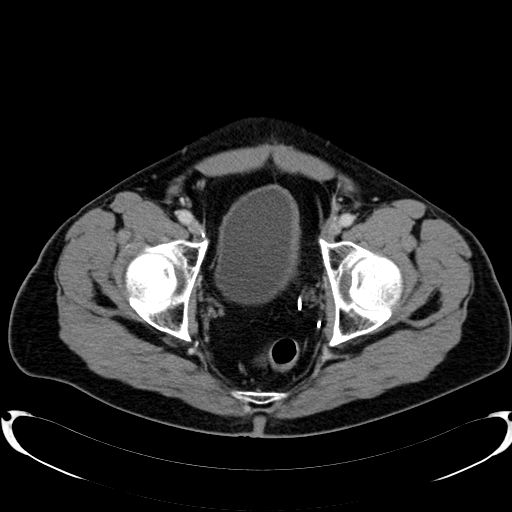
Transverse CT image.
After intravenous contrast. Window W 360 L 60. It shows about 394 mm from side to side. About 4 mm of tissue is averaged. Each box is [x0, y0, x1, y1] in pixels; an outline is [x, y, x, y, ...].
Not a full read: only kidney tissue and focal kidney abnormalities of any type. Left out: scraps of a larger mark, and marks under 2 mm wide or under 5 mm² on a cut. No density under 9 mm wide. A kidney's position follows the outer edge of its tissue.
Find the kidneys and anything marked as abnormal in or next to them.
The slice lies below the level of the kidneys, by about 16 cm; no kidney tissue is cut.